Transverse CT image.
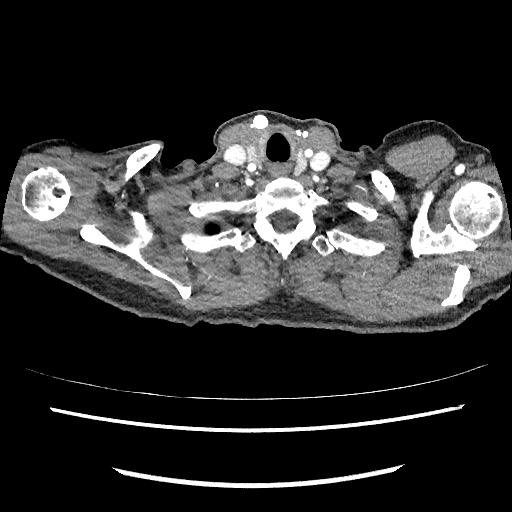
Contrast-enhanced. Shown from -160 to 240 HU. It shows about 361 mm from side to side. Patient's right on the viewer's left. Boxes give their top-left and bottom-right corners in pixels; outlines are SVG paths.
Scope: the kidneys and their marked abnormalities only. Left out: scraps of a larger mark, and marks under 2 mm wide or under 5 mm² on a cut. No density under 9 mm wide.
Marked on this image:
The slice lies above the level of the kidneys, by roughly 23 cm; no kidney tissue is cut.